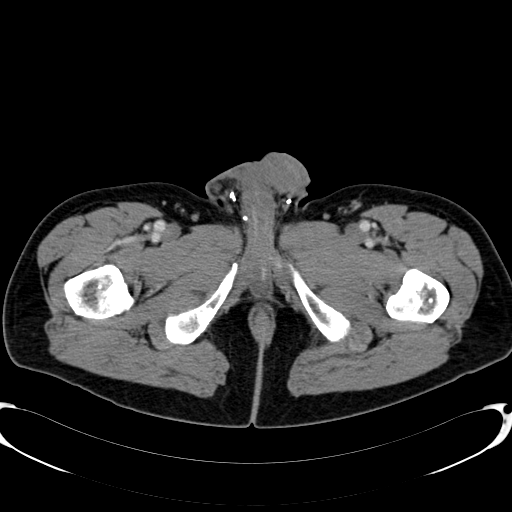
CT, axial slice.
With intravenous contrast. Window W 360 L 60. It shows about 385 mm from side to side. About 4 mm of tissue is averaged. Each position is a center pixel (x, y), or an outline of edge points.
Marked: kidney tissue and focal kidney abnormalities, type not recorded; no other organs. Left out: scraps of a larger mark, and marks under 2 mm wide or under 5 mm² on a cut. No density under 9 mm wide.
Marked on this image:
The slice lies below the level of the kidneys, by roughly 22 cm; no kidney tissue is cut.